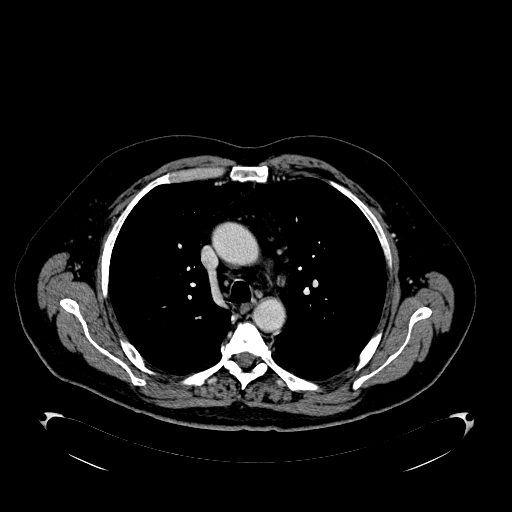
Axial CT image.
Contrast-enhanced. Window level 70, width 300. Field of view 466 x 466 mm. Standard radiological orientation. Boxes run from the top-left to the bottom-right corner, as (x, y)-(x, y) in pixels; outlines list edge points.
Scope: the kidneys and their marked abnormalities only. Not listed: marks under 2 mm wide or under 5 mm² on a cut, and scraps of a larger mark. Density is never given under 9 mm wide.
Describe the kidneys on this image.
This slice is about 22 cm above the level of the kidneys and shows no kidney.